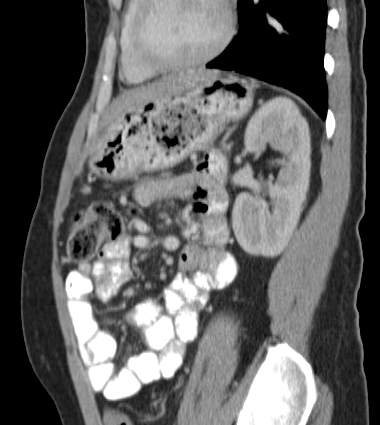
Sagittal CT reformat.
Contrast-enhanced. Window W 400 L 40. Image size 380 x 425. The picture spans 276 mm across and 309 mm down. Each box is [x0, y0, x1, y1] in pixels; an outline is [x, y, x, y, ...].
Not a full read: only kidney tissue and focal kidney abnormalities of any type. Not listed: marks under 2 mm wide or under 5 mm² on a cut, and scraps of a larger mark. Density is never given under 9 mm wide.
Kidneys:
Left kidney tissue: [231, 94, 313, 260].
No lesion is recorded in the left kidney on this cut.